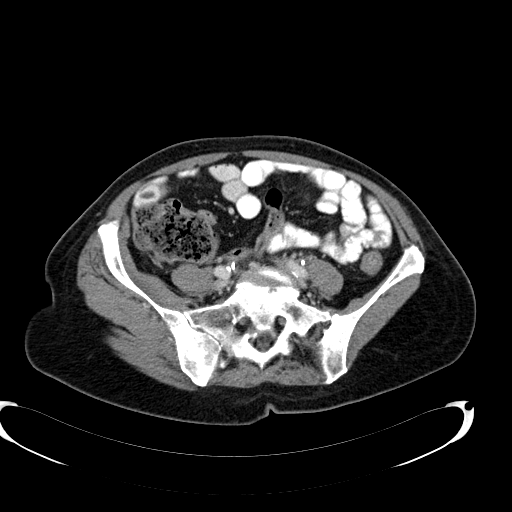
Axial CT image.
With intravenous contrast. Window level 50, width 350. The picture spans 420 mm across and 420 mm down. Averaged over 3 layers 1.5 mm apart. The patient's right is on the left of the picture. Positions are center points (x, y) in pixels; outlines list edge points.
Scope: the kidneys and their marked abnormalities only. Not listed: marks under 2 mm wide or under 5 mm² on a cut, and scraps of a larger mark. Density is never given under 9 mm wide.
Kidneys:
No kidney is on this slice, which lies roughly 8 cm below the level of the kidneys.